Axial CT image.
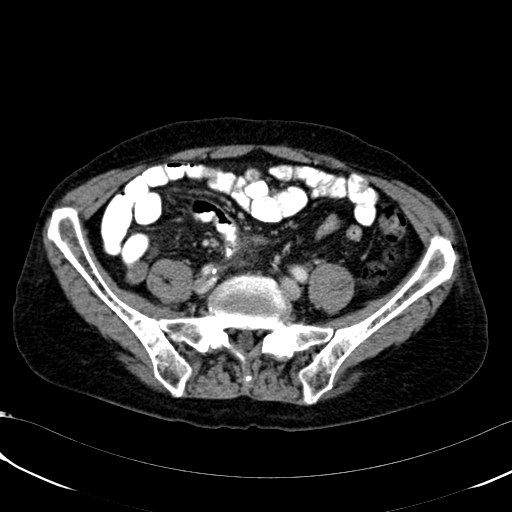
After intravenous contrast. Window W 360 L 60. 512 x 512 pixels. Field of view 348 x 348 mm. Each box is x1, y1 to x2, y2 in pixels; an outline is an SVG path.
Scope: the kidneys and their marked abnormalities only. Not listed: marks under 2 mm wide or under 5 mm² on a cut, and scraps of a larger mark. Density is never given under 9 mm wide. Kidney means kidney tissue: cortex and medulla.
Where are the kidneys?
The slice lies below the level of the kidneys, by about 5 cm; no kidney tissue is cut.
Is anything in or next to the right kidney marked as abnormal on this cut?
No.
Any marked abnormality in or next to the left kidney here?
No.